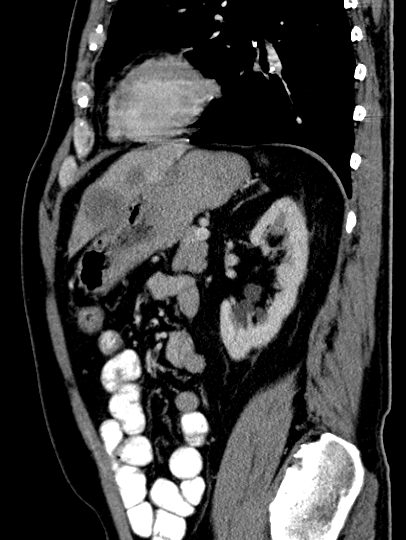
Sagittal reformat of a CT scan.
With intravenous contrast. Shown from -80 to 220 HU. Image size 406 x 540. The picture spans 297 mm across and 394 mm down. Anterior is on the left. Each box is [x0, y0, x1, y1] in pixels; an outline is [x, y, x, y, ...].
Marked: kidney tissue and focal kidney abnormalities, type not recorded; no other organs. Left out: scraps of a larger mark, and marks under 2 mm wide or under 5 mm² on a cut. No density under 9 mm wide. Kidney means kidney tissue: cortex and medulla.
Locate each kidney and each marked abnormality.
Left kidney tissue: outline [283, 197, 292, 198, 301, 209, 305, 217, 308, 230, 308, 260, 306, 273, 298, 288, 294, 306, 290, 313, 283, 320, 281, 328, 274, 338, 264, 347, 254, 348, 244, 358, 238, 360, 233, 359, 230, 357, 220, 337, 220, 306, 224, 300, 229, 300, 232, 302, 234, 304, 236, 320, 241, 322, 241, 324, 244, 326, 249, 323, 256, 323, 265, 314, 269, 304, 279, 289, 277, 282, 277, 269, 285, 255, 285, 252, 282, 246, 284, 238, 281, 235, 270, 236, 268, 238, 266, 254, 260, 247, 252, 245, 251, 233, 260, 218, 276, 201].
Marked area at the sinus of the left kidney, at [234, 299, 254, 318]; possibly part of the collecting system rather than a lesion; mean about 10 HU, close to water in density.